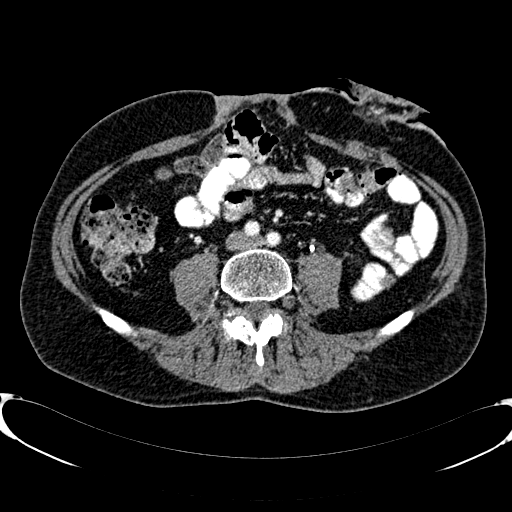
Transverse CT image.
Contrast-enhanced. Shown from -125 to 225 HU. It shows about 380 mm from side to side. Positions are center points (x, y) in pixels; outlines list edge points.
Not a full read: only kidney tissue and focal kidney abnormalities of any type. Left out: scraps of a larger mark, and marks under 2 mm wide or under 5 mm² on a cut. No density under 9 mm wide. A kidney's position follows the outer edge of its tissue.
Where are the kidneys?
The slice lies below the level of the kidneys, by about 4 cm; no kidney tissue is cut.
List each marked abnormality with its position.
None.